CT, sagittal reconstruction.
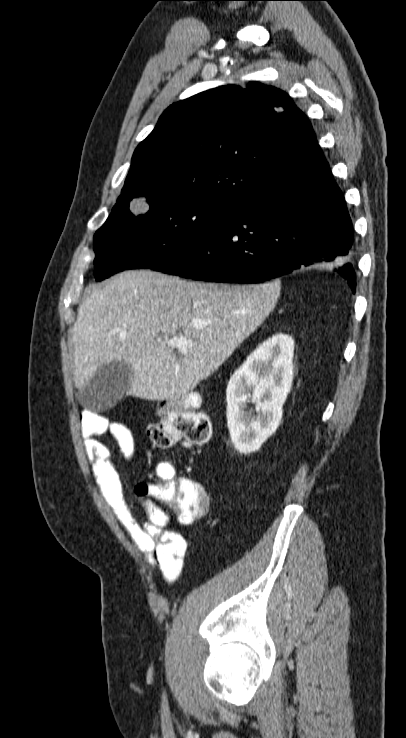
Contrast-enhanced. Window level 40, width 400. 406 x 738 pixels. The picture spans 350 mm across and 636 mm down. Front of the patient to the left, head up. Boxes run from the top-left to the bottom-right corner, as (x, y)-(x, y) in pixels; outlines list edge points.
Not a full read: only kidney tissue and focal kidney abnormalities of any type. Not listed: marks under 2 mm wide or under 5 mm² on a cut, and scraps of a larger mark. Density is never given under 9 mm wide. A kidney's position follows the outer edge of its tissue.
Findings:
The right renal parenchyma is at (224, 331)-(297, 457).
No focal abnormality is marked in the right kidney on this image.